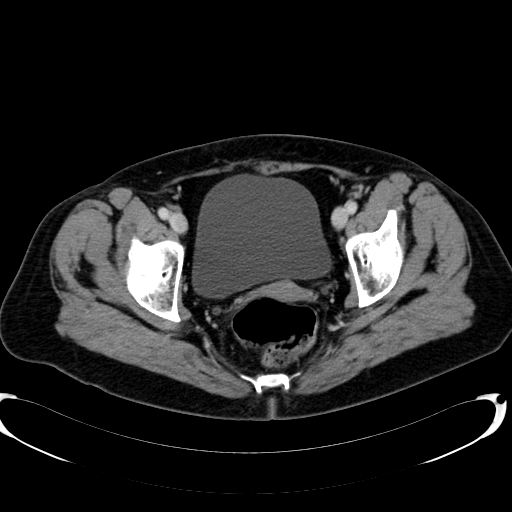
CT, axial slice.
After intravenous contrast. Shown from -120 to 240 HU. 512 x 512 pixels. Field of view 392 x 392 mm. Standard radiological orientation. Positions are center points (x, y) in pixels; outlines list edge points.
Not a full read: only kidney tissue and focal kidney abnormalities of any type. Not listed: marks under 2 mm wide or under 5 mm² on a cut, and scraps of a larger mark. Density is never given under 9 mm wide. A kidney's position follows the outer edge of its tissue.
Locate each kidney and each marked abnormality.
The slice lies below the level of the kidneys, by roughly 14 cm; no kidney tissue is cut.